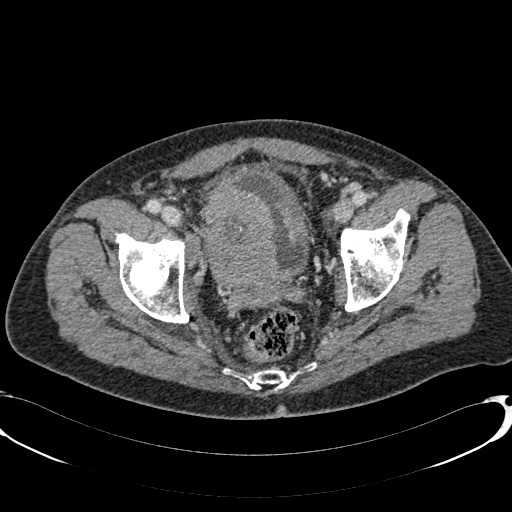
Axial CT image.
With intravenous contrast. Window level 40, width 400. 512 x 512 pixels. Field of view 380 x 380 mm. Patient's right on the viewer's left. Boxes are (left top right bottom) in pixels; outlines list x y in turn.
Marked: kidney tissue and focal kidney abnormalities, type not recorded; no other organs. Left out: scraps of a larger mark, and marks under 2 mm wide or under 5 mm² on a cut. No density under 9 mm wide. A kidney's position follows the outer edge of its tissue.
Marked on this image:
This slice is roughly 15 cm below the level of the kidneys and shows no kidney.